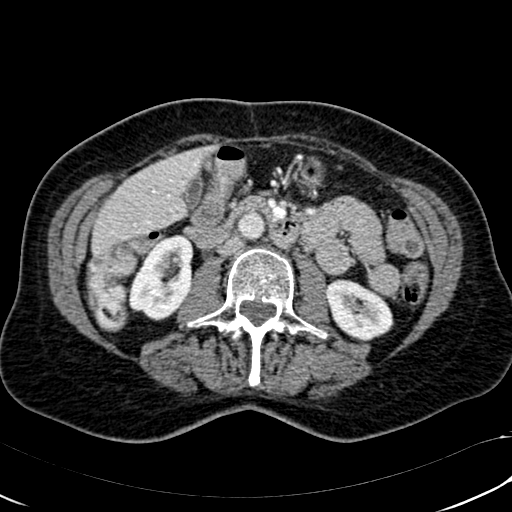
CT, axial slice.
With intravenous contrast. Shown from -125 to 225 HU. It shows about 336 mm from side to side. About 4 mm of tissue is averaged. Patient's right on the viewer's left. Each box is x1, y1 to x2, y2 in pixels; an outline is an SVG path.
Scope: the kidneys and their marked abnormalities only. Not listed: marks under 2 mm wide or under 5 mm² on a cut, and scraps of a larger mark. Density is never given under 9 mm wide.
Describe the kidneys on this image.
Right kidney tissue: x1=128 y1=234 x2=194 y2=322. The left renal parenchyma is at x1=325 y1=278 x2=395 y2=342; the slice crosses its lower pole.
No focal lesion is recorded in either kidney on this cut.